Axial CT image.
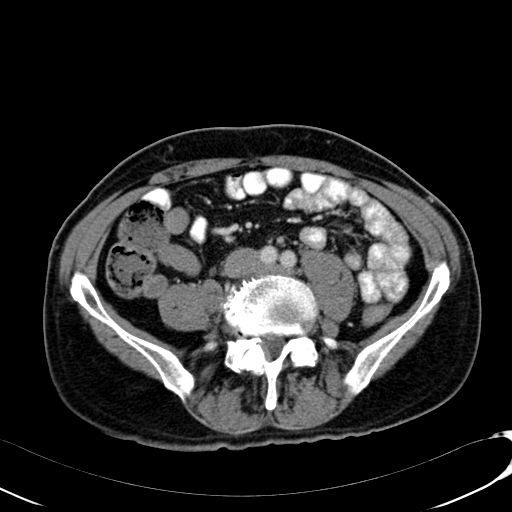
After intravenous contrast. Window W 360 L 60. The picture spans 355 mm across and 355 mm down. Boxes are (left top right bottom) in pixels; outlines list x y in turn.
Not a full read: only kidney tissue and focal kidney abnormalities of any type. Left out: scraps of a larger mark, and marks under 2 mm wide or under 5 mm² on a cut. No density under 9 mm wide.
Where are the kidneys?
The slice lies below the level of the kidneys, by roughly 3 cm; no kidney tissue is cut.
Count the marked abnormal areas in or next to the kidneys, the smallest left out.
None.